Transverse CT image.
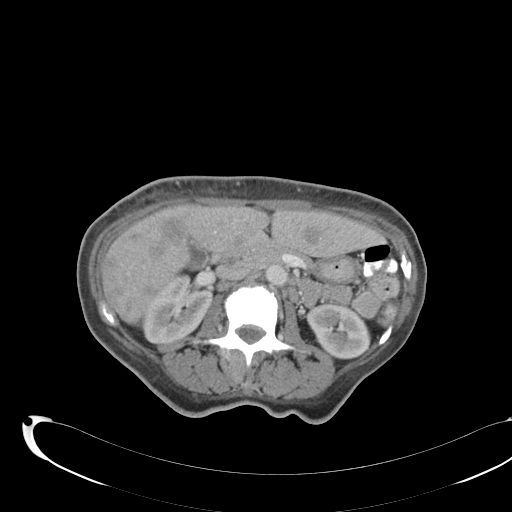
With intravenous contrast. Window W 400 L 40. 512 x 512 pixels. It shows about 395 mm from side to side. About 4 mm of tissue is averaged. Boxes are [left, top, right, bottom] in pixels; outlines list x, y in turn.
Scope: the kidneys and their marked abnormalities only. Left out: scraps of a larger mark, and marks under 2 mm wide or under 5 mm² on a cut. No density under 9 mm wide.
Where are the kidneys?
Right kidney [143, 274, 214, 345]. Left kidney tissue: [306, 303, 371, 360]; the slice crosses its lower pole.
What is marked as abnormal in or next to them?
No focal abnormality is marked in either kidney on this image.